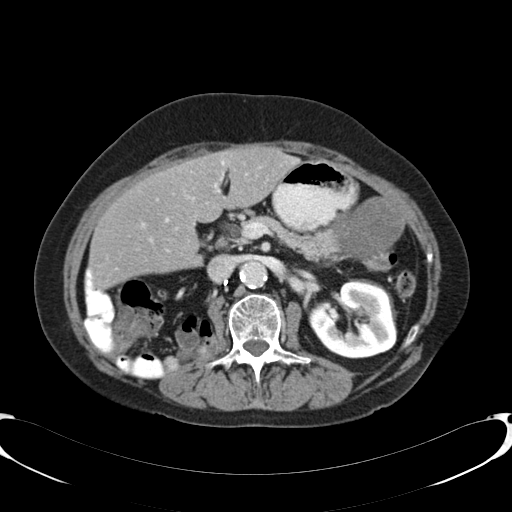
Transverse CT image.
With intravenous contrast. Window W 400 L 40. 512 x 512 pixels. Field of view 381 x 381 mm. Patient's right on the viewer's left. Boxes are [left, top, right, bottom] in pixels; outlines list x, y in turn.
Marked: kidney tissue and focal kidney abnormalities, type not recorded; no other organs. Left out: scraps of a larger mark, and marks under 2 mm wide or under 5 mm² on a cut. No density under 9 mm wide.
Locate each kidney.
The right renal fossa holds no kidney. Left kidney tissue: [308, 279, 398, 360].
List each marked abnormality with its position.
The left kidney shows no marked lesion here.